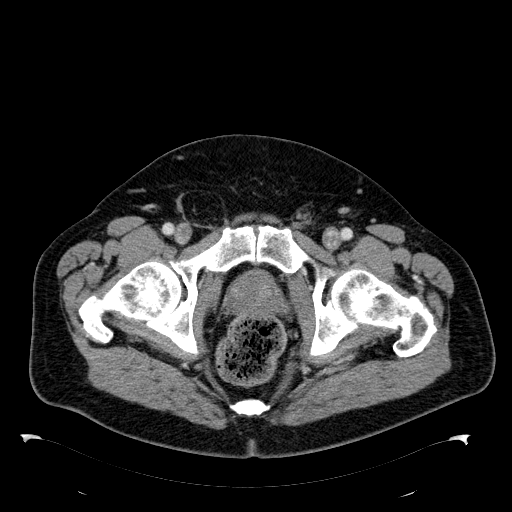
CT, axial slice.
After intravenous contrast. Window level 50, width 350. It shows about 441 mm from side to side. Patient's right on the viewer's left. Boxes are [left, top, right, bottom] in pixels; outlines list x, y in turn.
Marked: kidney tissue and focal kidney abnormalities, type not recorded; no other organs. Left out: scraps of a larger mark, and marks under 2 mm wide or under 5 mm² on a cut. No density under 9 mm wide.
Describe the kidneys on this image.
No kidney is on this slice, which lies about 19 cm below the level of the kidneys.